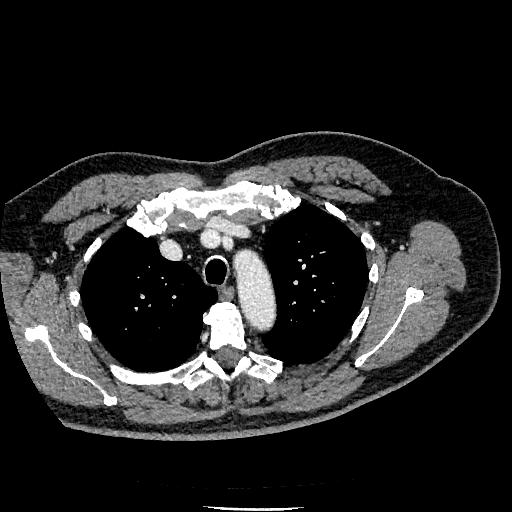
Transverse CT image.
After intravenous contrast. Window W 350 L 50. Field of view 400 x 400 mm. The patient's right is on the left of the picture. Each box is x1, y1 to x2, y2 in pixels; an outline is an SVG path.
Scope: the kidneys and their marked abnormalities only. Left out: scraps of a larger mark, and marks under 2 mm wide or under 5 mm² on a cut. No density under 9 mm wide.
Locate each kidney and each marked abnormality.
This slice is roughly 18 cm above the level of the kidney and shows no kidney.